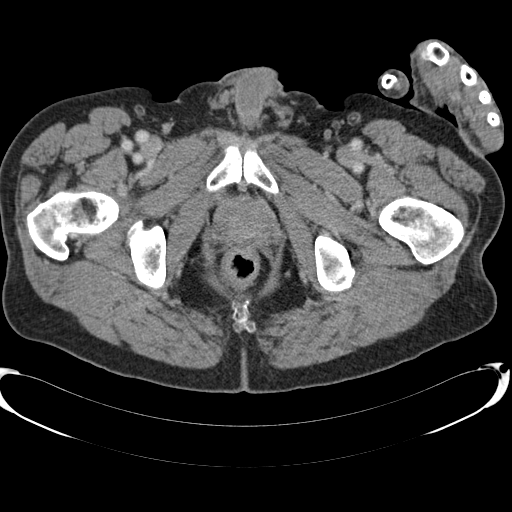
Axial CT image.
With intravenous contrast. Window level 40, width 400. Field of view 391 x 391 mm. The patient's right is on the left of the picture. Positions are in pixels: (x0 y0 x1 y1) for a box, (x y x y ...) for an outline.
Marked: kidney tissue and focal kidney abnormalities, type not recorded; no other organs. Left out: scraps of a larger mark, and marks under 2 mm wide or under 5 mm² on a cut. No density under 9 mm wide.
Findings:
No kidney is on this slice, which lies roughly 20 cm below the level of the kidneys.